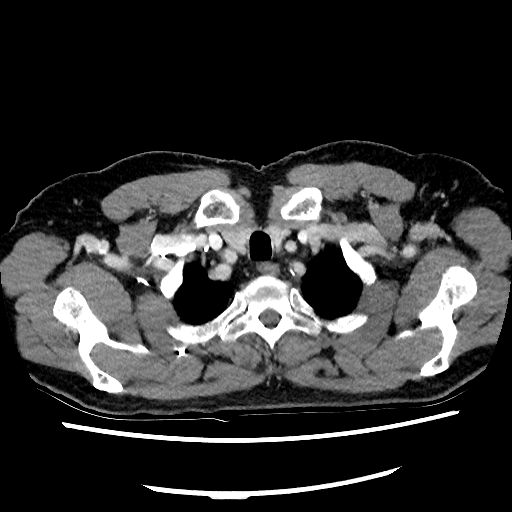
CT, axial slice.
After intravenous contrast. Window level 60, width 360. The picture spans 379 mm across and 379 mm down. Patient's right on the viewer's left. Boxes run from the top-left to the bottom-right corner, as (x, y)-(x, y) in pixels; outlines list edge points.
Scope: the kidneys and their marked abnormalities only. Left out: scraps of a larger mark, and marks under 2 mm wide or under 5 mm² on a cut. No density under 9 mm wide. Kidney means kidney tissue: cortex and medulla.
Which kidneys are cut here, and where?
This slice is roughly 27 cm above the level of the kidneys and shows no kidney.
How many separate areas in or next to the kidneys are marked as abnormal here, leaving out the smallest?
None.